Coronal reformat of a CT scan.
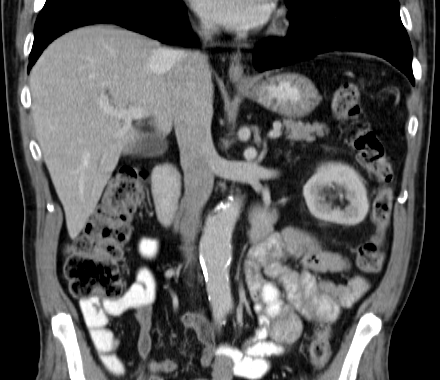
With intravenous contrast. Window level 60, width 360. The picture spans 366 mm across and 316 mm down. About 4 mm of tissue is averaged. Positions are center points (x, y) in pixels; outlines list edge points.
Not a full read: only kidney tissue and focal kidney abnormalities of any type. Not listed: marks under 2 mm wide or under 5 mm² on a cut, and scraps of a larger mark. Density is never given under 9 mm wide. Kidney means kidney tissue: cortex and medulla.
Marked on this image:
The right kidney is not seen on this cut. Left kidney tissue: outline (328, 164) (342, 164) (351, 168) (361, 178) (364, 185) (368, 197) (369, 207) (364, 219) (352, 227) (345, 227) (343, 225) (321, 220) (309, 210) (305, 198) (304, 186) (320, 166).
No focal abnormality is recorded in the left kidney on this cut.